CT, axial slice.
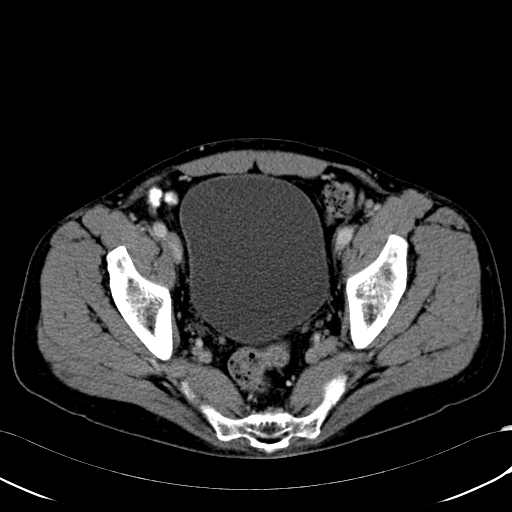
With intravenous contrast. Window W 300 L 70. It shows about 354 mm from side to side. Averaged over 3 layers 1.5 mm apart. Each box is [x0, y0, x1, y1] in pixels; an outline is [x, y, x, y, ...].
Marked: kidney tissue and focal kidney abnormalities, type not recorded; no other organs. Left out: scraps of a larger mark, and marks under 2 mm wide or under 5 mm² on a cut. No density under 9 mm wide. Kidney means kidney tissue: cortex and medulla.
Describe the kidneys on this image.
The slice lies below the level of the kidneys, by about 13 cm; no kidney tissue is cut.